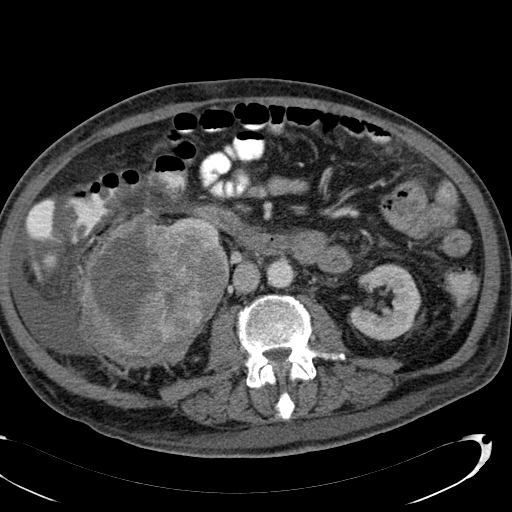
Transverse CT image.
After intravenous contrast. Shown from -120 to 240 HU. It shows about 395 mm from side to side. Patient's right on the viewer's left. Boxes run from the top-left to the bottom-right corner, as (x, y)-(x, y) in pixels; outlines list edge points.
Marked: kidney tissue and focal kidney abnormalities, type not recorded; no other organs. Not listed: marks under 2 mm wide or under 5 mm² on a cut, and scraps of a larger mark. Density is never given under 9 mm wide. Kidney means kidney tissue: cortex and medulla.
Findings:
Right kidney tissue: in two parts, outline (85, 260) (87, 260) (87, 265) (85, 270) (84, 278) (82, 281) (82, 304) (79, 305) (77, 298) (77, 285) (80, 271) and (189, 215)-(222, 239). Left kidney tissue: outline (386, 264) (394, 264) (395, 266) (402, 267) (410, 273) (413, 280) (415, 281) (417, 289) (419, 290) (421, 305) (419, 311) (416, 313) (415, 319) (413, 320) (413, 324) (410, 331) (403, 334) (402, 336) (395, 338) (394, 340) (384, 341) (376, 340) (375, 338) (369, 337) (366, 334) (360, 332) (351, 321) (350, 312) (353, 310) (354, 307) (362, 306) (370, 311) (375, 312) (379, 316) (383, 316) (386, 310) (390, 311) (393, 309) (394, 294) (393, 291) (387, 286) (379, 286) (372, 292) (367, 292) (359, 285) (360, 277) (368, 272) (371, 272) (375, 268) (385, 266); the slice crosses its lower pole.
Focal abnormality of the right kidney, 131 x 111 mm, outline (145, 213) (149, 213) (155, 218) (157, 224) (162, 226) (172, 226) (181, 220) (198, 220) (211, 227) (218, 236) (220, 247) (226, 257) (228, 271) (227, 288) (211, 318) (194, 340) (181, 362) (157, 367) (128, 368) (107, 358) (101, 357) (94, 351) (83, 335) (80, 329) (82, 280) (84, 277) (89, 254) (99, 238) (112, 227) (124, 223) (132, 218); about 50 HU inside.
The left kidney shows no marked focal abnormality here.